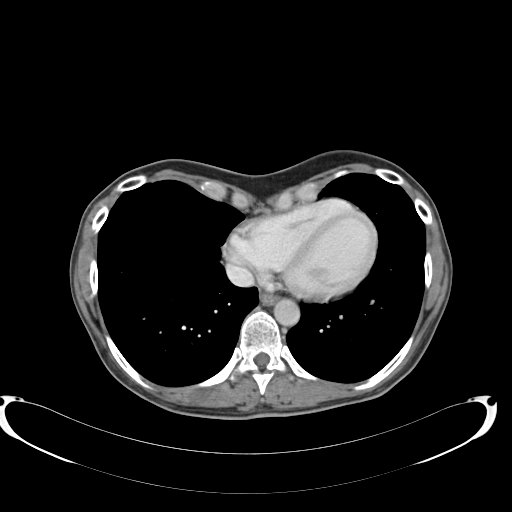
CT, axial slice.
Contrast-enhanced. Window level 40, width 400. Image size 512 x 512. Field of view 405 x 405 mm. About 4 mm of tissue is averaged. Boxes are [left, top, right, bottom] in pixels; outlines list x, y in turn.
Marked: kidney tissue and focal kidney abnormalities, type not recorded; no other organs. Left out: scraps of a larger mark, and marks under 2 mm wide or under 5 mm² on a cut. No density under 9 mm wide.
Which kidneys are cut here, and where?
This slice is roughly 6 cm above the level of the kidney and shows no kidney.
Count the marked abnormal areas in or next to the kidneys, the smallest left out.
None.